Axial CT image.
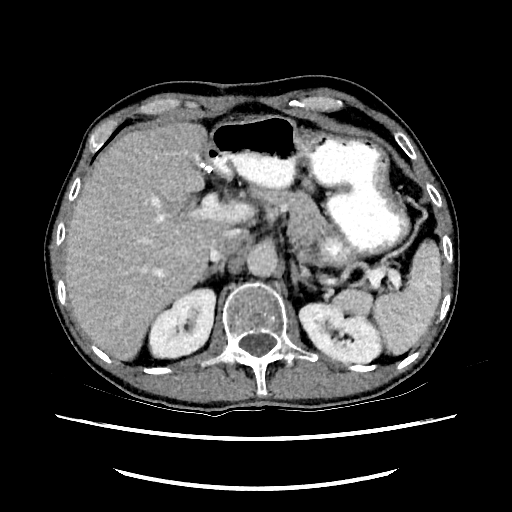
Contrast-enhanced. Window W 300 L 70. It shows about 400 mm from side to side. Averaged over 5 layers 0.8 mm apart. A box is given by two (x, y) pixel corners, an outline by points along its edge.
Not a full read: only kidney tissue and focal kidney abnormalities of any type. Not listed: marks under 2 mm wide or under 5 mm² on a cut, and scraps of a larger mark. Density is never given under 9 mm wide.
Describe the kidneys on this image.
The right renal parenchyma is at (148, 288)-(218, 361), cut through its upper pole. Left kidney tissue: (297, 302)-(383, 366).
No focal abnormality is marked in either kidney on this image.